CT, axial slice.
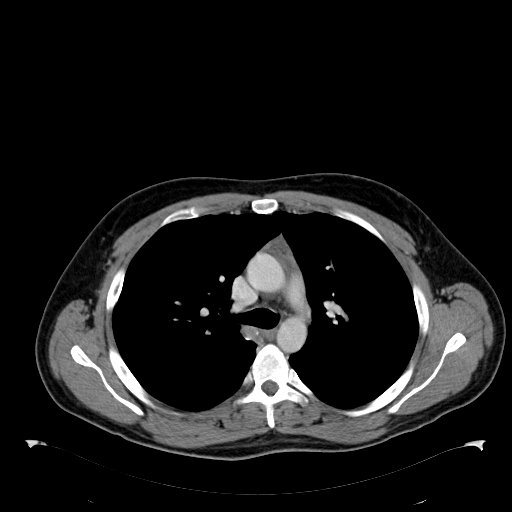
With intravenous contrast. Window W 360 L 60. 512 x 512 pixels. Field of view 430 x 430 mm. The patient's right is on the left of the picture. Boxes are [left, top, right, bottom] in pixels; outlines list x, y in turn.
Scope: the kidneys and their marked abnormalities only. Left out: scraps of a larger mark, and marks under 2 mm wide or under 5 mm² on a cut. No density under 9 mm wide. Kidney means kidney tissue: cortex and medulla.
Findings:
No kidney is on this slice, which lies about 18 cm above the level of the kidneys.